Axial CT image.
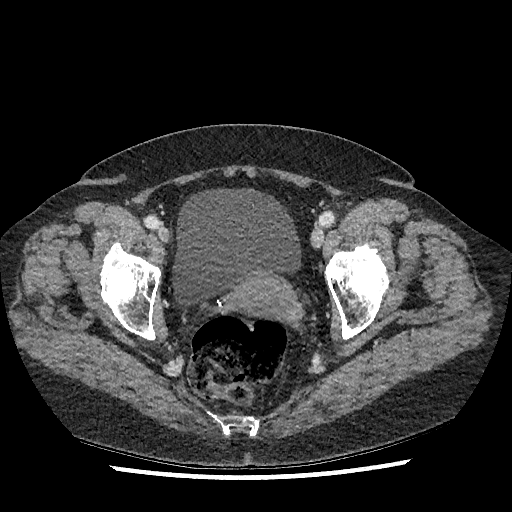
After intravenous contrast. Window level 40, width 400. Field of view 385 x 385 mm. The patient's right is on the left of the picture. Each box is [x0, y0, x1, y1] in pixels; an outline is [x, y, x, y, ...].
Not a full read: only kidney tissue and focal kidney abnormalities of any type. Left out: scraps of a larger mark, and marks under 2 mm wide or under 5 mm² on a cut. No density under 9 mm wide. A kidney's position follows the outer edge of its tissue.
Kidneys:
The slice lies below the level of the kidneys, by roughly 15 cm; no kidney tissue is cut.